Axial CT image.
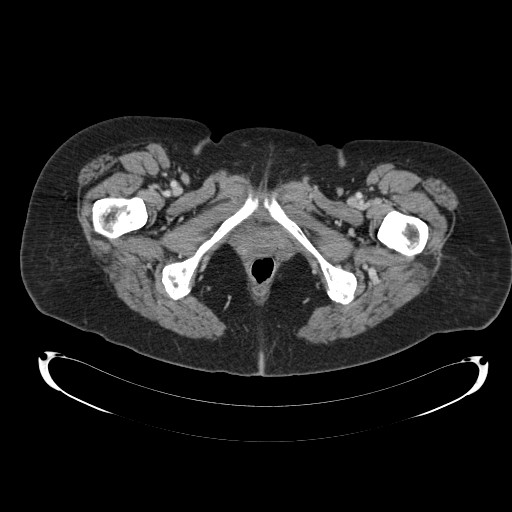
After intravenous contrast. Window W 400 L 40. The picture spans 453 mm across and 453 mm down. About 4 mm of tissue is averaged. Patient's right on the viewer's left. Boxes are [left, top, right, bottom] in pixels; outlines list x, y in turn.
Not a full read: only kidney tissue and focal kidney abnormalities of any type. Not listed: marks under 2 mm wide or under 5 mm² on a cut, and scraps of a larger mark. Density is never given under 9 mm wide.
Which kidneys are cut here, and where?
The slice lies below the level of the kidneys, by about 20 cm; no kidney tissue is cut.
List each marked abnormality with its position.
None.